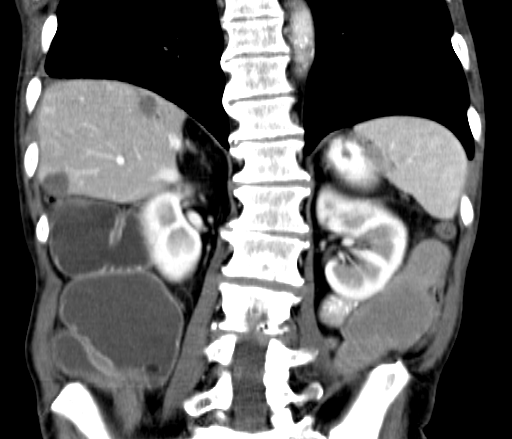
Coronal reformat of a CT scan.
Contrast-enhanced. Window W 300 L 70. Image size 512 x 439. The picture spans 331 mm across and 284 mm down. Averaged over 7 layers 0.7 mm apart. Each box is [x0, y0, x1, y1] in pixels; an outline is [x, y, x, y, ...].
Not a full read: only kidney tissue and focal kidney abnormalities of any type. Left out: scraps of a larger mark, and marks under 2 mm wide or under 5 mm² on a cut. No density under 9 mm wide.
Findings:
Right kidney [142, 188, 203, 280]. The left renal parenchyma is at [315, 189, 408, 301].
No focal lesion is recorded in either kidney on this cut.